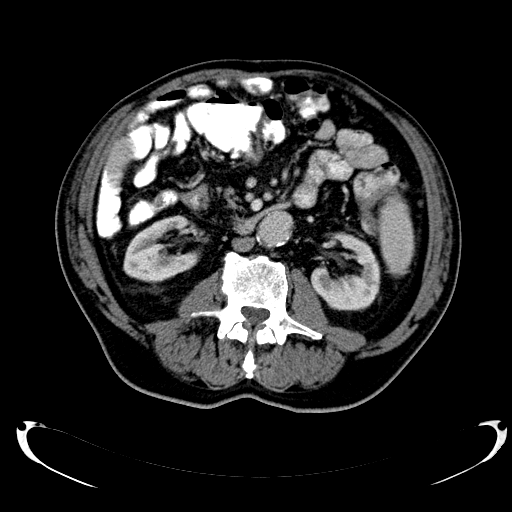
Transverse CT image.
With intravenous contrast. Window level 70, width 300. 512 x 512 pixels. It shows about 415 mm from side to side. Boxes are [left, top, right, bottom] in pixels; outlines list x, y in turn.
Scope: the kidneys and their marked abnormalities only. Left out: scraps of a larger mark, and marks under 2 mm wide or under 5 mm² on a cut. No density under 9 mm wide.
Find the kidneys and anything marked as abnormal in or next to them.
The right renal parenchyma is at [121, 214, 200, 284]; the slice crosses its middle third. Left kidney [310, 231, 382, 313]; the slice crosses its middle third.
No focal abnormality is marked in the right kidney on this image.